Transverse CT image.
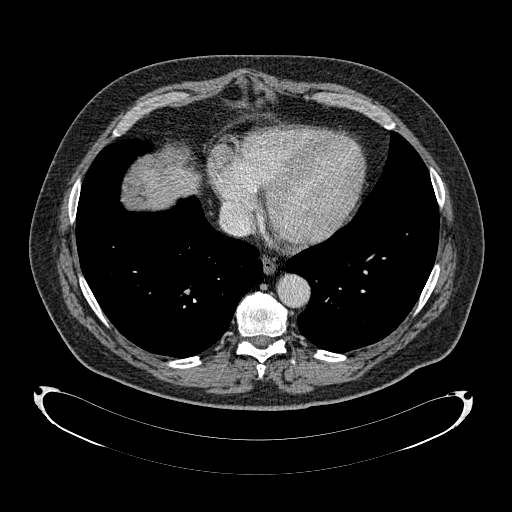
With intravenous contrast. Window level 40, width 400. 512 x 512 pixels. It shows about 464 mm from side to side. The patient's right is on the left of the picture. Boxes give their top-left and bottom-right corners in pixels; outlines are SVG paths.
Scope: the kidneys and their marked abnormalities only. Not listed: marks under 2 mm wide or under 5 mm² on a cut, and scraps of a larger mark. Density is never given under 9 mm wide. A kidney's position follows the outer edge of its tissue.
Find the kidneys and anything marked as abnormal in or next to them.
No kidney is on this slice, which lies about 8 cm above the level of the kidneys.